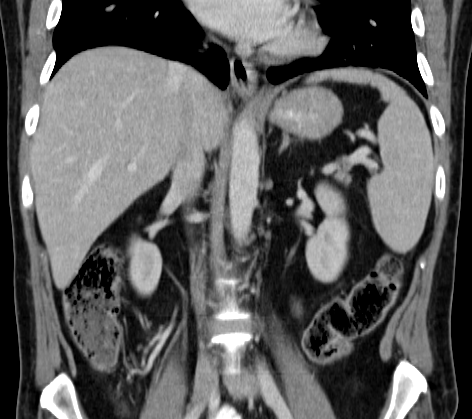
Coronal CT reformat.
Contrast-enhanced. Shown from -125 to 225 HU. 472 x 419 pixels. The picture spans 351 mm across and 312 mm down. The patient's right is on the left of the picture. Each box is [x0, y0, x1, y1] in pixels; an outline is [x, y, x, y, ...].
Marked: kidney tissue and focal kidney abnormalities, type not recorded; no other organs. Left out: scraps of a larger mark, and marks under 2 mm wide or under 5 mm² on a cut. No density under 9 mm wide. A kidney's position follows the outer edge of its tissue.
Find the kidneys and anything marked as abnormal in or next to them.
Right kidney tissue: outline [138, 239, 144, 242, 154, 243, 160, 252, 163, 262, 159, 282, 155, 290, 149, 295, 142, 295, 139, 293, 133, 285, 130, 278, 131, 257, 129, 250, 132, 243]. Left kidney tissue: outline [320, 185, 327, 185, 331, 189, 339, 193, 343, 199, 345, 209, 342, 216, 344, 217, 347, 223, 349, 231, 347, 243, 347, 256, 344, 265, 339, 275, 332, 282, 327, 283, 320, 282, 313, 276, 312, 272, 309, 269, 306, 257, 306, 249, 309, 238, 317, 234, 317, 229, 325, 218, 324, 211, 317, 201, 316, 196, 316, 191].
No focal abnormality is marked in either kidney on this image.